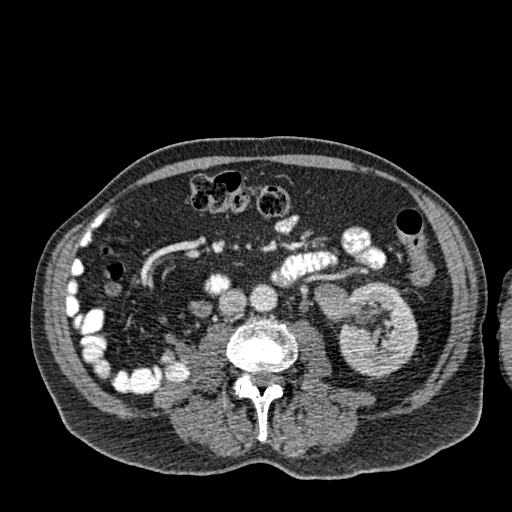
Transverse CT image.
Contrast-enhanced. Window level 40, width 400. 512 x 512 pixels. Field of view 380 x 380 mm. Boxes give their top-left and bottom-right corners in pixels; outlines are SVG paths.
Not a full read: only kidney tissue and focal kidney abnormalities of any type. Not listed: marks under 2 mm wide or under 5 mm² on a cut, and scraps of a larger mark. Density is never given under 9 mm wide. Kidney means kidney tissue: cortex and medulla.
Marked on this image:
The right kidney is not seen on this cut. Left kidney tissue: outline M369 284H385L397 290L411 308L418 329V342L415 352L411 359L400 369L385 377H371L355 370L342 356L338 346L341 330L347 323L352 328L350 329H351L364 330L367 332L370 340L378 346L383 345L391 335V332L394 329V328L391 322V317L386 311L381 309L379 306H380L376 303H356L353 301V293L359 288Z.
No focal abnormality is recorded in the left kidney on this cut.